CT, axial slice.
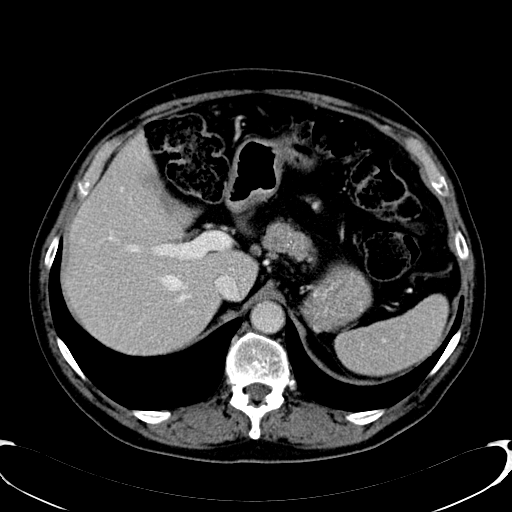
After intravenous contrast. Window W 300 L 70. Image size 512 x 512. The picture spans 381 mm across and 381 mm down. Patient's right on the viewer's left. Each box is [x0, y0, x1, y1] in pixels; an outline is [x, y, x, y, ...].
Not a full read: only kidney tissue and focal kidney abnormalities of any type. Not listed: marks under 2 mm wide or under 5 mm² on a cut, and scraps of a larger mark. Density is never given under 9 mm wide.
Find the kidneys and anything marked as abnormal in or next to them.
This slice is roughly 3 cm above the level of the kidneys and shows no kidney.